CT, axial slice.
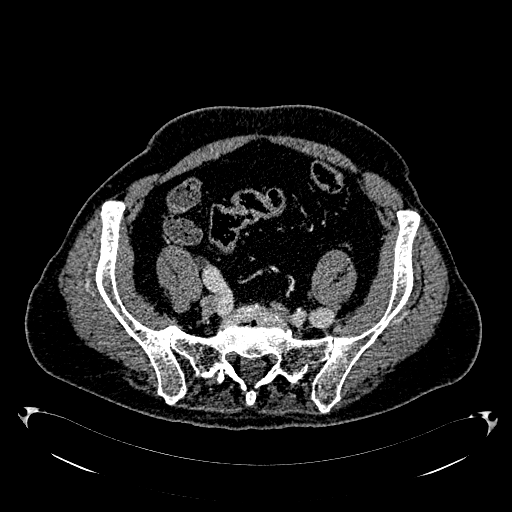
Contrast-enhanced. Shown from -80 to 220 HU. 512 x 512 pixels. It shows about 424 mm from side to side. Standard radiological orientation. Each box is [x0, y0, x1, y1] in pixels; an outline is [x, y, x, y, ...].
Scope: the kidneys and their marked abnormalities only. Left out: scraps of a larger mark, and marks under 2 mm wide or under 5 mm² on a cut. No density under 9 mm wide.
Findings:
The slice lies below the level of the kidney, by roughly 8 cm; no kidney tissue is cut.